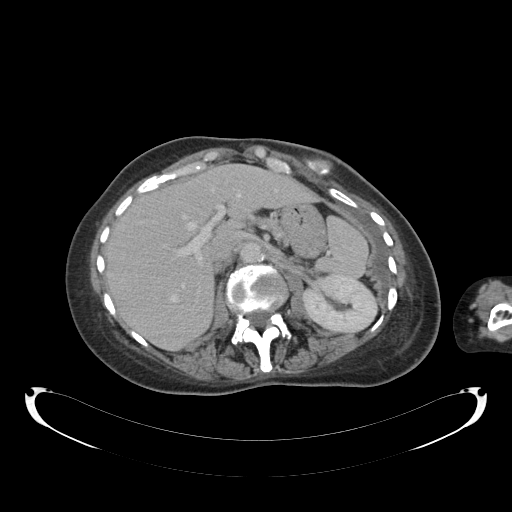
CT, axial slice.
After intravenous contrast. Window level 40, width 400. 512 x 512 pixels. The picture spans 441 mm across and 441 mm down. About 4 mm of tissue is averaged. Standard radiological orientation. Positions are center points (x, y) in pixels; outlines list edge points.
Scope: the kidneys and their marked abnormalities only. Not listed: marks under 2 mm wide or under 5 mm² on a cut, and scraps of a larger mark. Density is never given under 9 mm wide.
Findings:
The right kidney is not seen on this cut. Left kidney tissue: outline (329, 275) (345, 275) (353, 278) (364, 284) (372, 292) (378, 304) (378, 314) (371, 325) (364, 330) (356, 333) (335, 332) (317, 324) (307, 314) (303, 302) (303, 294) (305, 290) (321, 278).